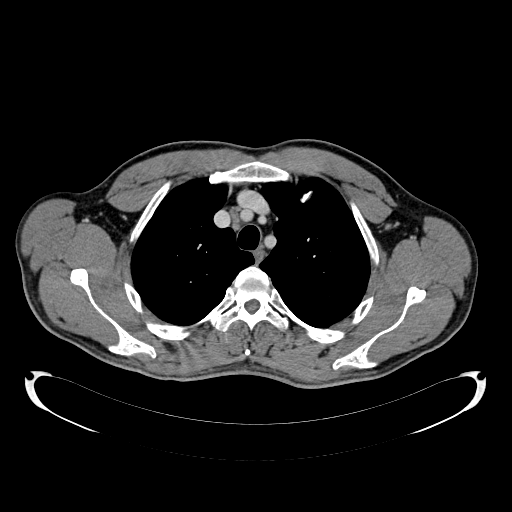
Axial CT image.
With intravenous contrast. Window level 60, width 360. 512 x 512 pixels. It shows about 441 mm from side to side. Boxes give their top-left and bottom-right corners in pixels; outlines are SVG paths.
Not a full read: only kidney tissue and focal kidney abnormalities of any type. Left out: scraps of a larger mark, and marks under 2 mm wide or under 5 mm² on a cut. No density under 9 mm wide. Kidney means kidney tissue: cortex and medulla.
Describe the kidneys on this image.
The slice lies above the level of the kidneys, by roughly 24 cm; no kidney tissue is cut.